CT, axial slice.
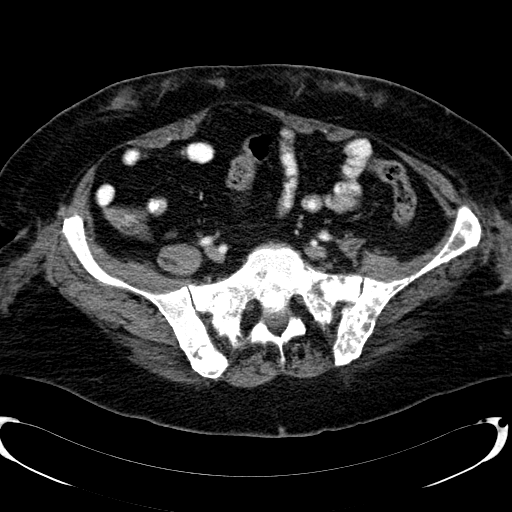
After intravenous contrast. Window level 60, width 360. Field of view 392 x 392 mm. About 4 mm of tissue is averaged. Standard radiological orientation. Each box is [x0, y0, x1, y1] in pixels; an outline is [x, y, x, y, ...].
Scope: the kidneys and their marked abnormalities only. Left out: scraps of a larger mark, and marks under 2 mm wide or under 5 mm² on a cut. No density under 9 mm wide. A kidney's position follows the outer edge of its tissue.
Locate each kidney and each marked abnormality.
The slice lies below the level of the kidneys, by about 9 cm; no kidney tissue is cut.